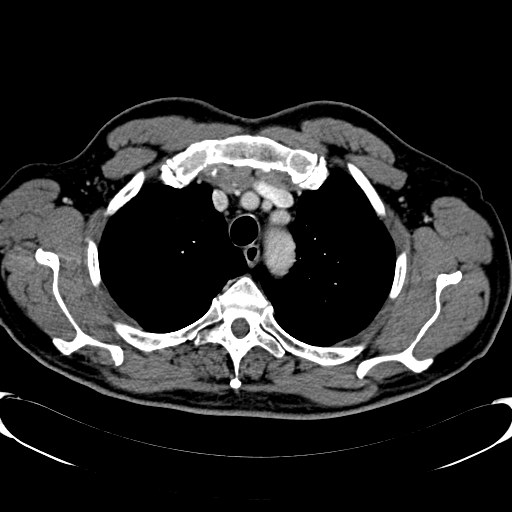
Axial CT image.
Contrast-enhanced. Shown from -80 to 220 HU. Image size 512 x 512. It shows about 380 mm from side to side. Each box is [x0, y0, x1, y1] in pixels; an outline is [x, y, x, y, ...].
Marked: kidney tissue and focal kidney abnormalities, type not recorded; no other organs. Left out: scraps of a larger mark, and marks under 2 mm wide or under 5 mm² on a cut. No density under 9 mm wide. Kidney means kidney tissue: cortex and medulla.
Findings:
This slice is about 23 cm above the level of the kidneys and shows no kidney.